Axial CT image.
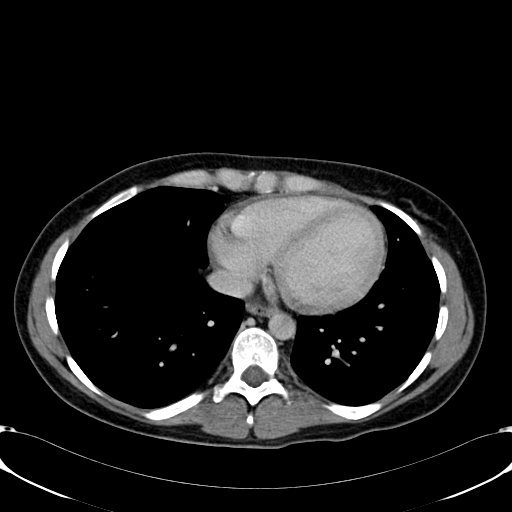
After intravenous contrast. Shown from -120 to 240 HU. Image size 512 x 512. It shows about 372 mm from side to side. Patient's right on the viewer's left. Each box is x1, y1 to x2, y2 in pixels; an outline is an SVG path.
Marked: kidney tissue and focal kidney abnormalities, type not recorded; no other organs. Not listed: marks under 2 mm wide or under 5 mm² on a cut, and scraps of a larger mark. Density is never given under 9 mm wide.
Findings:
This slice is roughly 5 cm above the level of the kidneys and shows no kidney.